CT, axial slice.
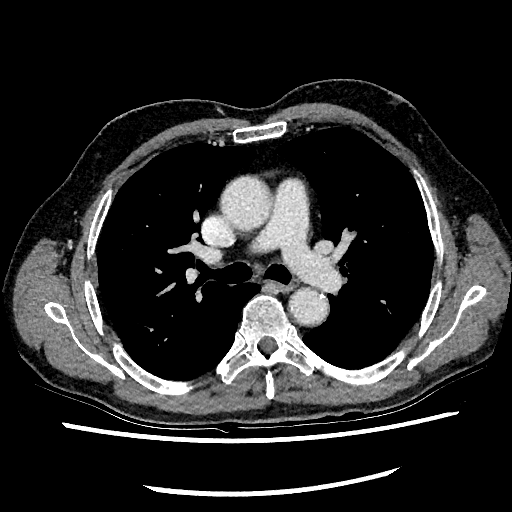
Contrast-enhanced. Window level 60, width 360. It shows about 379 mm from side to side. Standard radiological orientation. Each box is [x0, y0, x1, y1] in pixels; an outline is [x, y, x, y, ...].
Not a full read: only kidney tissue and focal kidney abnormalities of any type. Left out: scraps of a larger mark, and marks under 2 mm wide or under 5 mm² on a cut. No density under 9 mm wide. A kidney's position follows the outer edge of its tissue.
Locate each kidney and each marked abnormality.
The slice lies above the level of the kidneys, by roughly 17 cm; no kidney tissue is cut.